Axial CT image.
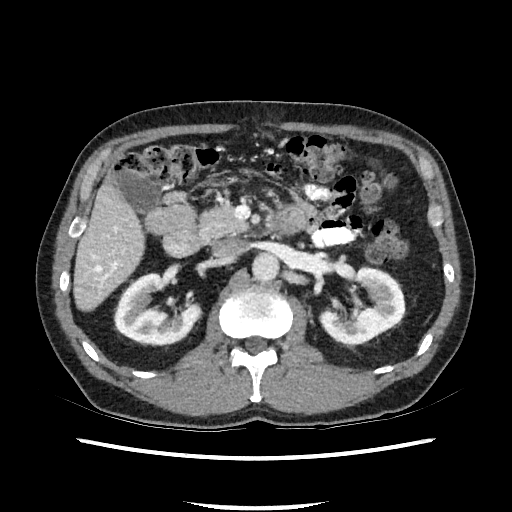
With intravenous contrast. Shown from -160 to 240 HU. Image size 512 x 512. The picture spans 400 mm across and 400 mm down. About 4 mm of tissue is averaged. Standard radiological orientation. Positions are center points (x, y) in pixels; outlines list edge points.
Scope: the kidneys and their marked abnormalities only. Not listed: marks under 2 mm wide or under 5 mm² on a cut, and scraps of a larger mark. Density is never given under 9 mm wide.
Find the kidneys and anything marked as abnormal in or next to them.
Right kidney tissue: outline (148, 274) (159, 275) (161, 282) (163, 283) (163, 288) (151, 293) (150, 301) (147, 303) (146, 306) (147, 310) (160, 312) (161, 314) (165, 314) (168, 316) (170, 319) (172, 319) (175, 315) (179, 315) (183, 311) (185, 311) (188, 306) (192, 305) (193, 303) (196, 303) (200, 307) (201, 314) (193, 324) (191, 330) (182, 339) (172, 344) (143, 344) (138, 342) (137, 340) (127, 337) (126, 335) (120, 333) (116, 329) (115, 312) (116, 308) (118, 307) (120, 297) (136, 280), at the level of its interpolar region. Left kidney tissue: outline (362, 268) (378, 269) (384, 271) (396, 280) (403, 293) (405, 314) (403, 315) (401, 321) (393, 328) (386, 330) (385, 332) (377, 335) (376, 337) (368, 340) (367, 342) (360, 344) (344, 344) (335, 340) (331, 335) (326, 332) (323, 324) (321, 323) (321, 314) (324, 311) (330, 311) (337, 314) (343, 320) (348, 320) (354, 317) (355, 315) (359, 315) (362, 311) (374, 305) (374, 303) (372, 302) (369, 293) (364, 287) (362, 287) (357, 280) (358, 270); the slice crosses its interpolar region.
No focal abnormality is marked in either kidney on this image.